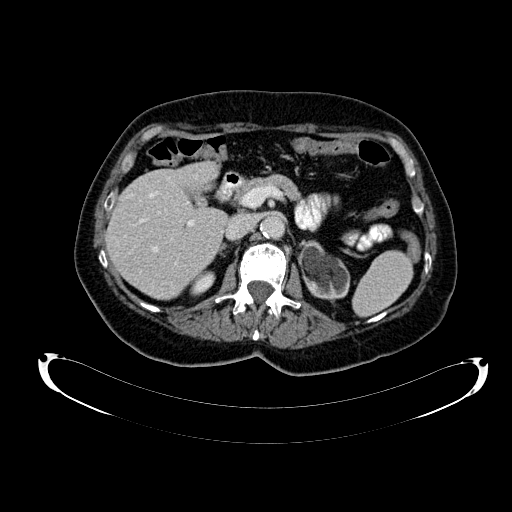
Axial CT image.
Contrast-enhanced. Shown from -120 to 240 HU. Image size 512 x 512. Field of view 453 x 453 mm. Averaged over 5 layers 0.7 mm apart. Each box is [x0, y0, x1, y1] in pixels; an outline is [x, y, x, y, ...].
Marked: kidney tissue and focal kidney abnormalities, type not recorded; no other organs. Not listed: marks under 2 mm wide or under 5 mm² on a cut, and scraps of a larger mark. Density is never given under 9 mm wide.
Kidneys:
Right kidney tissue: outline [207, 272, 212, 272, 214, 274, 215, 276, 214, 283, 212, 284, 206, 292, 197, 295, 192, 294, 191, 288, 193, 284, 202, 275, 206, 274]; the slice crosses its upper third. Left kidney tissue: outline [338, 260, 347, 268, 350, 274, 350, 286, 347, 293, 343, 297, 335, 300, 326, 300, 314, 296, 307, 289, 303, 280, 303, 273, 307, 275, 309, 279, 314, 284, 322, 289, 332, 290, 341, 288, 347, 280, 347, 275, 342, 267, 338, 263], cut through its middle third.
No focal abnormality is marked in either kidney on this image.